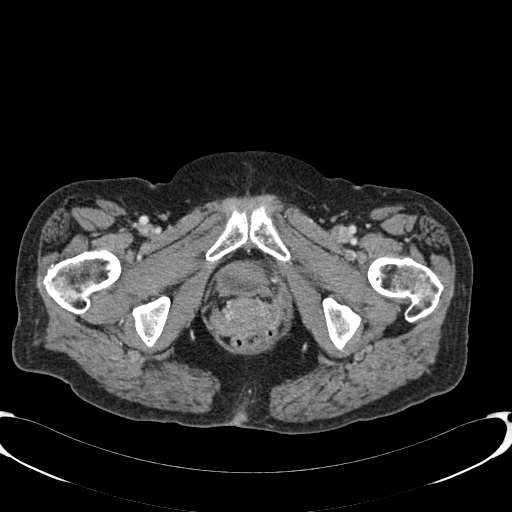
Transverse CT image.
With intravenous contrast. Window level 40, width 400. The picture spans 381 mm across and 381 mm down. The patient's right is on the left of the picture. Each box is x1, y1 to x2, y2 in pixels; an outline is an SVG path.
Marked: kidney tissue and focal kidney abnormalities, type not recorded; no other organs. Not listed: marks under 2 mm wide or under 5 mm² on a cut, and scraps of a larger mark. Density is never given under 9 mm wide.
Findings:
This slice is roughly 16 cm below the level of the kidney and shows no kidney.